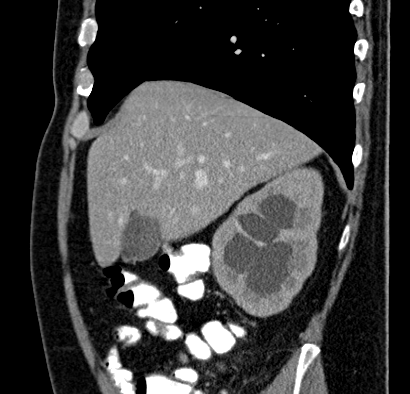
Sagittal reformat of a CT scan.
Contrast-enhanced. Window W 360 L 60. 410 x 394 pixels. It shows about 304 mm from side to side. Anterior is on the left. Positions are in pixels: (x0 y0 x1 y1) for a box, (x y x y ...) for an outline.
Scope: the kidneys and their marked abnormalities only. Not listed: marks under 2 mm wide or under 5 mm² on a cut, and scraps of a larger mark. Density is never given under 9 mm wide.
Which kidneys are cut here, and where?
Right kidney tissue: (210 166 326 319).
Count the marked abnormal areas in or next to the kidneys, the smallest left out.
None.
No focal abnormality is marked in the right kidney on this image.